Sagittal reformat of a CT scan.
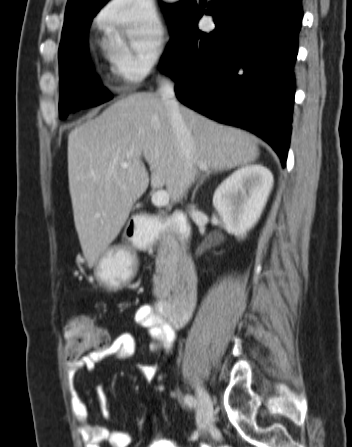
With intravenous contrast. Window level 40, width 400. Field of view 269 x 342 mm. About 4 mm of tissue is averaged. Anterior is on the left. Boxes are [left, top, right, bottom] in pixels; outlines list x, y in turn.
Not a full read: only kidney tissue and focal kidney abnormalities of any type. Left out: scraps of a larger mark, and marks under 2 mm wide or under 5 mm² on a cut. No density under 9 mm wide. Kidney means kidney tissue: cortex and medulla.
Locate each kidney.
Right kidney tissue: outline [253, 164, 259, 164, 266, 167, 272, 174, 273, 184, 261, 216, 255, 225, 247, 232, 244, 238, 240, 239, 236, 236, 230, 235, 225, 230, 221, 223, 220, 216, 213, 206, 213, 196, 215, 191, 222, 182, 232, 174, 240, 170, 242, 167].
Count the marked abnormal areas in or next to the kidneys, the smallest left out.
None.
The right kidney shows no marked lesion here.